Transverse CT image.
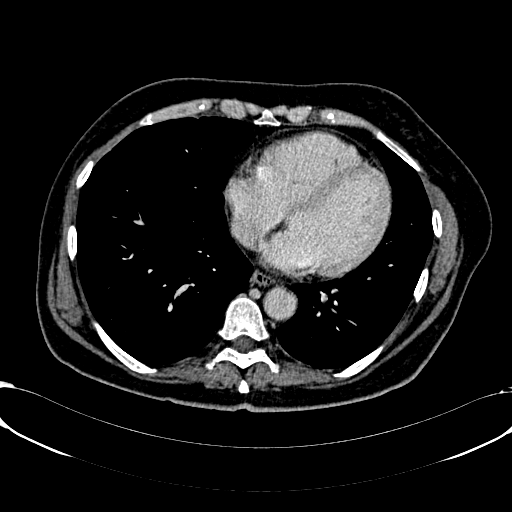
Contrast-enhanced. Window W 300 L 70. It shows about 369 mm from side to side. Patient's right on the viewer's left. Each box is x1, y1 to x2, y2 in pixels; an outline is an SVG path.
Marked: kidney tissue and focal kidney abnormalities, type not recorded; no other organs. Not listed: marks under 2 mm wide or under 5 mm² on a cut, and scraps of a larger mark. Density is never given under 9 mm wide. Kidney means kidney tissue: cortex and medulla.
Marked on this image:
This slice is roughly 8 cm above the level of the kidneys and shows no kidney.